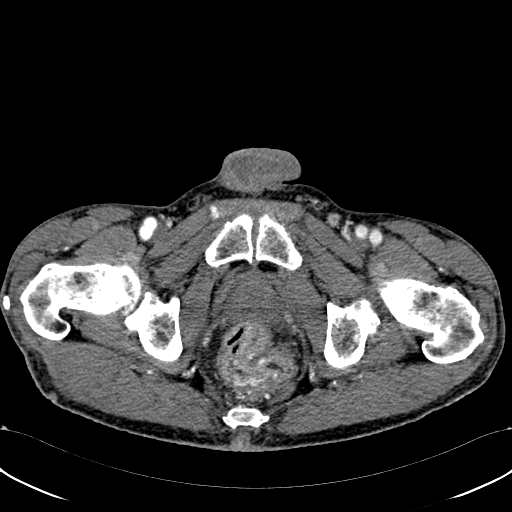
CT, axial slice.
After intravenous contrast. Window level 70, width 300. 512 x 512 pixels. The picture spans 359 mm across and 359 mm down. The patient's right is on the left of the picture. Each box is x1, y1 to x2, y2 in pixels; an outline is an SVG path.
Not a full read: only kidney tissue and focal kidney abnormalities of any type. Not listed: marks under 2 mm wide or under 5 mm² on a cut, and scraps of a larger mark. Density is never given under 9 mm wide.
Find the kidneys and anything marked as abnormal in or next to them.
This slice is roughly 18 cm below the level of the kidney and shows no kidney.